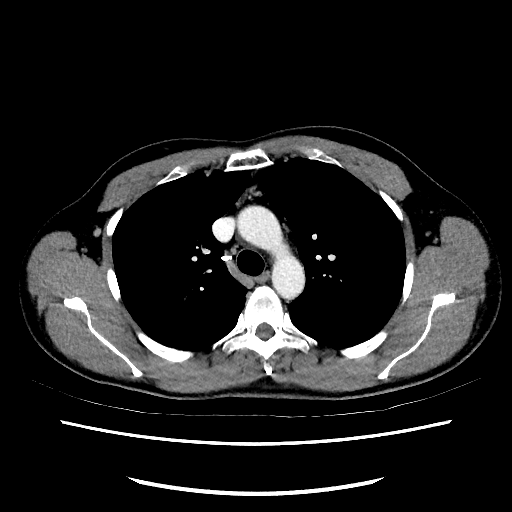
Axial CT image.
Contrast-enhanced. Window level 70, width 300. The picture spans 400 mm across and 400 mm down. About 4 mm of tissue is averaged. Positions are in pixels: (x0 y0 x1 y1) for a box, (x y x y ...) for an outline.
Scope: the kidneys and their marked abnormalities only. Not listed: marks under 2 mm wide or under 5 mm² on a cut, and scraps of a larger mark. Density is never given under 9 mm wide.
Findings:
The slice lies above the level of the kidneys, by roughly 21 cm; no kidney tissue is cut.